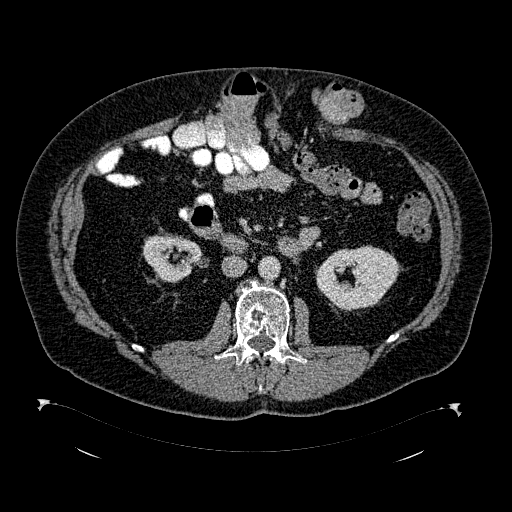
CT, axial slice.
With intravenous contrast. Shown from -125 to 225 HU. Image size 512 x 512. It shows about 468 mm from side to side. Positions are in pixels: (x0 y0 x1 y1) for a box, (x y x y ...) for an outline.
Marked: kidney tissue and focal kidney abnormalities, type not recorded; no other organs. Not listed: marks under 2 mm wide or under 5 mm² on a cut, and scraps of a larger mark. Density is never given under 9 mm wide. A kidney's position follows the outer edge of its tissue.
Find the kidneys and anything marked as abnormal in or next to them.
Right kidney (141 233 204 285). Left kidney (315 244 400 313).
No focal abnormality is marked in either kidney on this image.